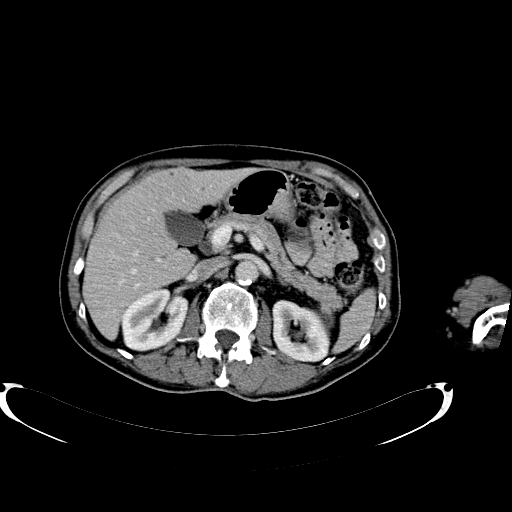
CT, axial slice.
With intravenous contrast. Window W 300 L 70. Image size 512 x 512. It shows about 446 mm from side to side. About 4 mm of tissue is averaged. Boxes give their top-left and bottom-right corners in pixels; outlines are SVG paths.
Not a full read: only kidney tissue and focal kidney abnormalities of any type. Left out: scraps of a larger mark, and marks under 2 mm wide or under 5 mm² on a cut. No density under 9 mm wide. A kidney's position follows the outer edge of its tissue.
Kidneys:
The right renal parenchyma is at x1=121 y1=288 x2=190 y2=353. Left kidney x1=271 y1=298 x2=331 y2=364.
No focal abnormality is marked in either kidney on this image.